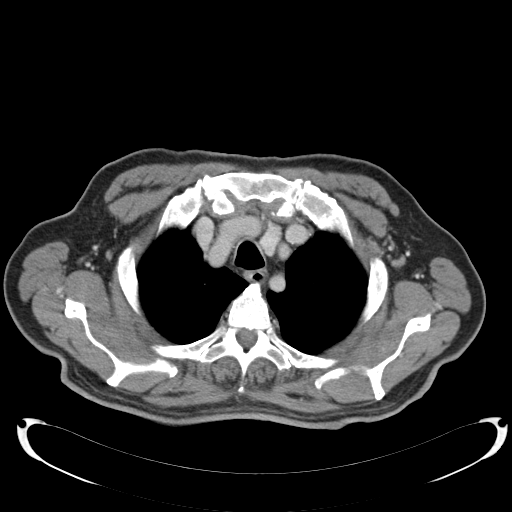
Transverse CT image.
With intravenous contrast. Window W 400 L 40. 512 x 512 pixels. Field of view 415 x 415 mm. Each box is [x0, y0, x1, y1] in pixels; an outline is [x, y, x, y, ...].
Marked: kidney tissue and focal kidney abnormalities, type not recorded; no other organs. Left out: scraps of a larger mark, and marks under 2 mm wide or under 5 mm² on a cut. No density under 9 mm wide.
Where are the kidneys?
The slice lies above the level of the kidneys, by about 27 cm; no kidney tissue is cut.
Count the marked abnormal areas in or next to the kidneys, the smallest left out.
None.